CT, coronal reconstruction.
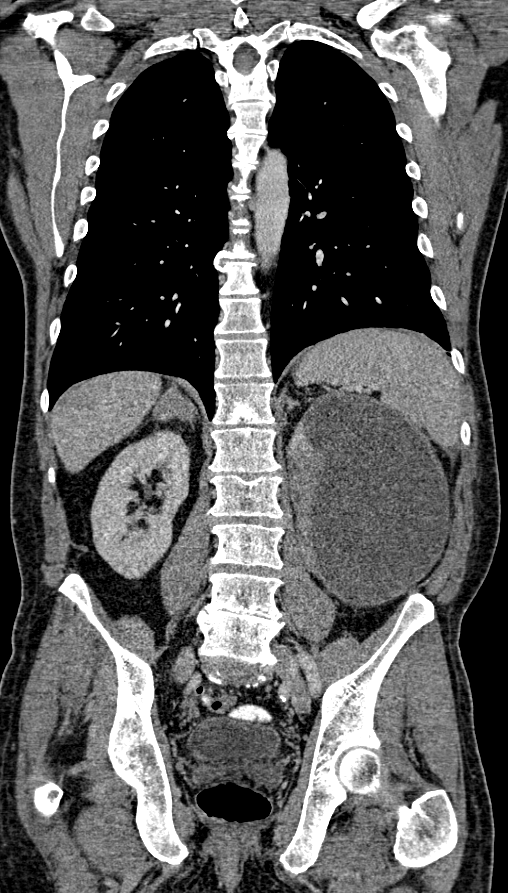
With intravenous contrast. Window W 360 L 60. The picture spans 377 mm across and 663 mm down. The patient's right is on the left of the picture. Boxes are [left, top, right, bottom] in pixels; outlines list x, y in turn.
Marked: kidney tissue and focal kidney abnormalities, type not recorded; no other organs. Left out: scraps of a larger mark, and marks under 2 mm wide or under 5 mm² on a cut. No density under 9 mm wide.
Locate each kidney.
Right kidney tissue: outline [160, 432, 170, 432, 179, 436, 188, 449, 190, 454, 189, 493, 187, 497, 181, 502, 171, 519, 171, 541, 167, 551, 154, 563, 143, 577, 128, 578, 122, 576, 112, 566, 109, 565, 97, 550, 92, 534, 90, 511, 93, 506, 93, 503, 96, 500, 101, 480, 111, 468, 114, 460, 128, 447]. Left kidney tissue: outline [300, 426, 304, 438, 309, 446, 318, 455, 320, 467, 320, 479, 318, 483, 318, 488, 311, 501, 309, 508, 310, 519, 314, 532, 311, 540, 311, 543, 315, 551, 315, 555, 312, 560, 312, 561, 316, 565, 316, 570, 314, 571, 311, 571, 308, 568, 299, 548, 295, 509, 288, 491, 287, 484, 286, 458].
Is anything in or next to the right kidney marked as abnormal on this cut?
No. No focal abnormality is marked in the right kidney on this image.
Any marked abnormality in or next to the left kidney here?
Yes. 162 x 112 mm focal abnormality of the left kidney, outline [330, 393, 364, 394, 372, 398, 374, 400, 373, 403, 375, 405, 398, 411, 404, 415, 421, 433, 426, 441, 438, 463, 447, 487, 448, 514, 450, 523, 447, 538, 435, 566, 418, 585, 411, 587, 411, 590, 408, 593, 391, 602, 378, 606, 367, 606, 338, 599, 321, 584, 318, 580, 319, 578, 315, 576, 312, 571, 316, 568, 316, 567, 312, 562, 315, 553, 311, 544, 311, 538, 314, 531, 310, 521, 309, 506, 318, 487, 320, 469, 318, 457, 303, 438, 301, 426, 307, 413, 323, 399, 322, 395]; about 10 HU inside, hypodense to the adjacent parenchyma (60 HU).